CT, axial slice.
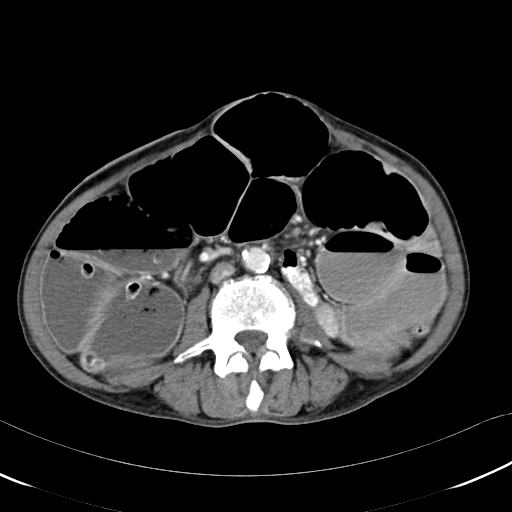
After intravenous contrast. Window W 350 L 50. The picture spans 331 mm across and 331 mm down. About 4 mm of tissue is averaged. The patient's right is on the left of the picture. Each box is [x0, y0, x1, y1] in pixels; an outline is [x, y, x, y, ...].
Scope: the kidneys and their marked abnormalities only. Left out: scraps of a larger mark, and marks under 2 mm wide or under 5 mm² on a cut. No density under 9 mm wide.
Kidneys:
No kidney is on this slice, which lies roughly 3 cm below the level of the kidneys.